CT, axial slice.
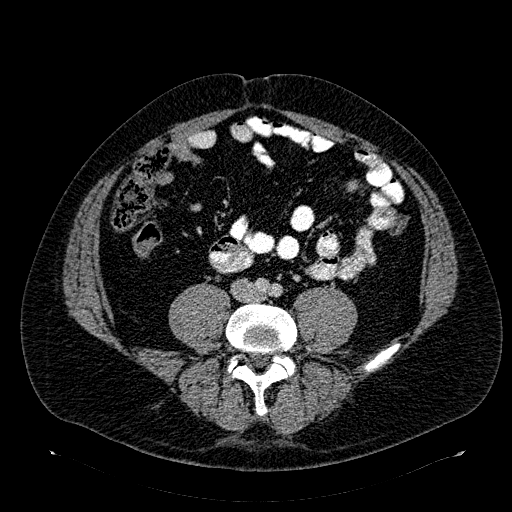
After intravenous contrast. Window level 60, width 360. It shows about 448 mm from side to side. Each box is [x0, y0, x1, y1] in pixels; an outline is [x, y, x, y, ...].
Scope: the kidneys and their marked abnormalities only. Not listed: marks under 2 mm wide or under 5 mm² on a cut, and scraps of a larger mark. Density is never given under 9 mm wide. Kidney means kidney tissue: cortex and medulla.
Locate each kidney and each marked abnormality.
The slice lies below the level of the kidneys, by roughly 4 cm; no kidney tissue is cut.